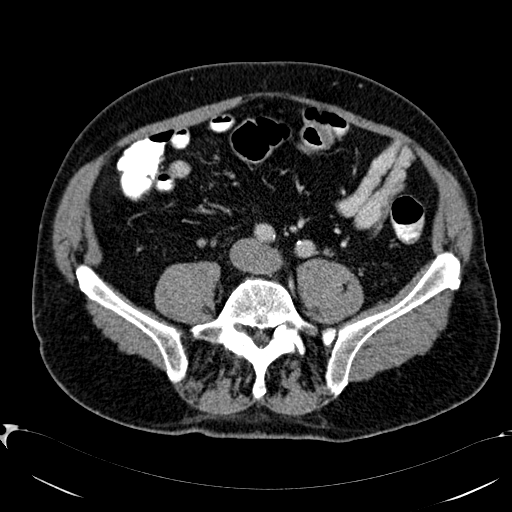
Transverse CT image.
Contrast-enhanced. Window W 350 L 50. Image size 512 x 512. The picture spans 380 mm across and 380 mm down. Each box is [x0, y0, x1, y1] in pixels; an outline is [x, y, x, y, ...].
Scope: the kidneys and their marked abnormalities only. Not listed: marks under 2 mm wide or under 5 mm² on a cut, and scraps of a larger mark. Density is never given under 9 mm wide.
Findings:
No kidney is on this slice, which lies about 5 cm below the level of the kidney.